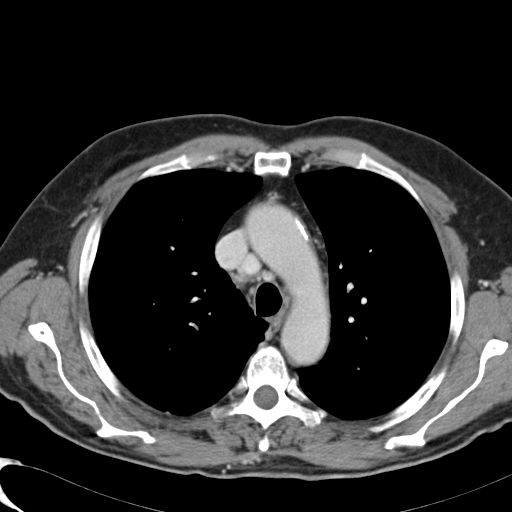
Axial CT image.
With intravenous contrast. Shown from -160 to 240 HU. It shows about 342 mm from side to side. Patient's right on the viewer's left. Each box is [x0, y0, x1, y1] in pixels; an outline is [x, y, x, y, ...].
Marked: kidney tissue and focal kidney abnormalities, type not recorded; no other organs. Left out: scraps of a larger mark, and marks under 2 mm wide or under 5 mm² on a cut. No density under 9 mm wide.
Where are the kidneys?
No kidney is on this slice, which lies roughly 19 cm above the level of the kidneys.
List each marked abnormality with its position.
None.